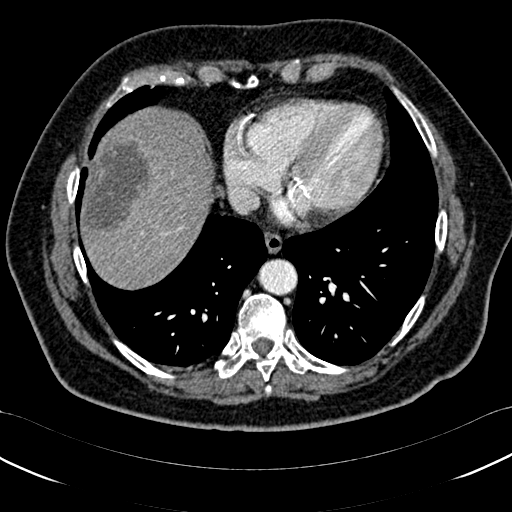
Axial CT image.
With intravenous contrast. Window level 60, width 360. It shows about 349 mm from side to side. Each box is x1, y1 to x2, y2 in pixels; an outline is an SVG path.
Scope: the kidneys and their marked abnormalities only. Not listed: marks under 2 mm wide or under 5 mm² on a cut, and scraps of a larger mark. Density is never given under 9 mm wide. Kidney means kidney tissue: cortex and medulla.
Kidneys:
No kidney is on this slice, which lies about 5 cm above the level of the kidneys.